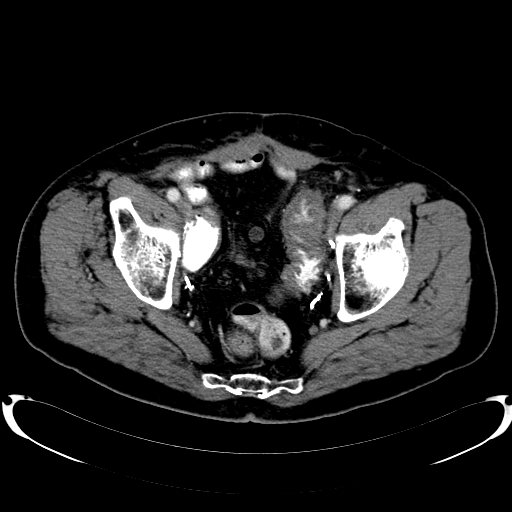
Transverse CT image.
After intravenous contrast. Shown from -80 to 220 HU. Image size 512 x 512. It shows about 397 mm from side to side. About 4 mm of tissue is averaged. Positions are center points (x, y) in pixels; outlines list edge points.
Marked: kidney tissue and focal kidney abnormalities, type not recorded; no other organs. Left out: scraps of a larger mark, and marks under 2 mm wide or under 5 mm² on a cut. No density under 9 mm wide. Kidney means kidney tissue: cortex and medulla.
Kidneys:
No kidney is on this slice, which lies roughly 13 cm below the level of the kidneys.